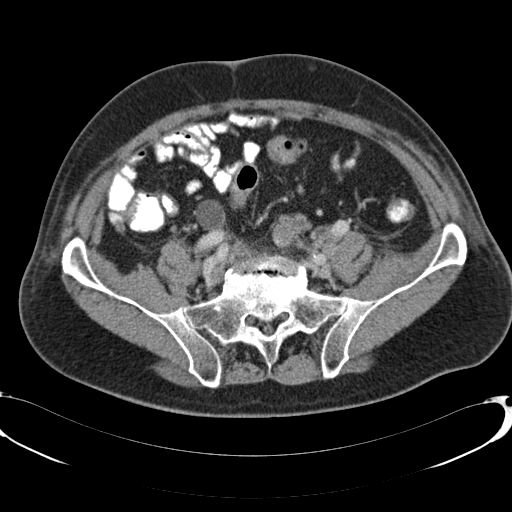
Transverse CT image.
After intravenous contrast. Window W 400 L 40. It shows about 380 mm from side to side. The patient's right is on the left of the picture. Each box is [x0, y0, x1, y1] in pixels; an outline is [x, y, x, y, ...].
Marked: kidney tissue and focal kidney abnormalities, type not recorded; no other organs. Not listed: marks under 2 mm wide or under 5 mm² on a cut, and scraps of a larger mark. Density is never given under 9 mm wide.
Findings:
No kidney is on this slice, which lies about 7 cm below the level of the kidneys.